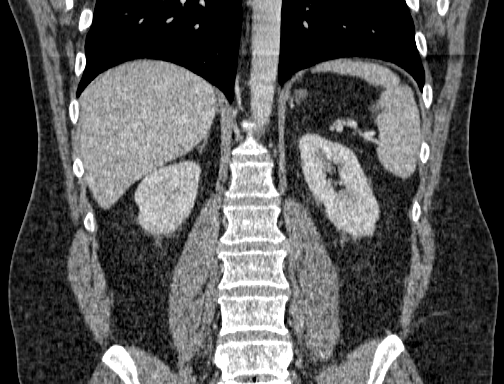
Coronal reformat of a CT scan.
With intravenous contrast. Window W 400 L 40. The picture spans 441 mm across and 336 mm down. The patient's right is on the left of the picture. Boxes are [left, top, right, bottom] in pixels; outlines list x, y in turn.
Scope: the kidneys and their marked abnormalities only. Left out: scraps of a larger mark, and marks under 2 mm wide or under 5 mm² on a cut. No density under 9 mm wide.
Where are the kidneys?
The right renal parenchyma is at [132, 158, 202, 235]. The left renal parenchyma is at [297, 130, 382, 239].
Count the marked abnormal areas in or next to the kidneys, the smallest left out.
None.
No focal abnormality is marked in either kidney on this image.